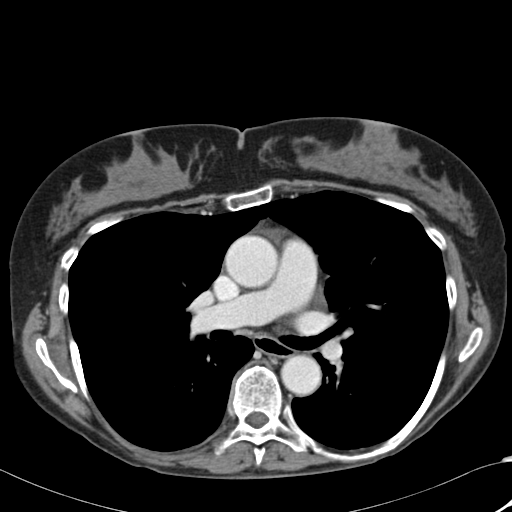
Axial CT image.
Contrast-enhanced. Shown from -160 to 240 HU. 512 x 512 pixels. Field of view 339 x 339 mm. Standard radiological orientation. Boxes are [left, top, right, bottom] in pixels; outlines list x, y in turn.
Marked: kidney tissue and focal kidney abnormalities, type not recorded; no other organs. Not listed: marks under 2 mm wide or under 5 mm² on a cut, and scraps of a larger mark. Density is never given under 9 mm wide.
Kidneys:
No kidney is on this slice, which lies about 14 cm above the level of the kidney.